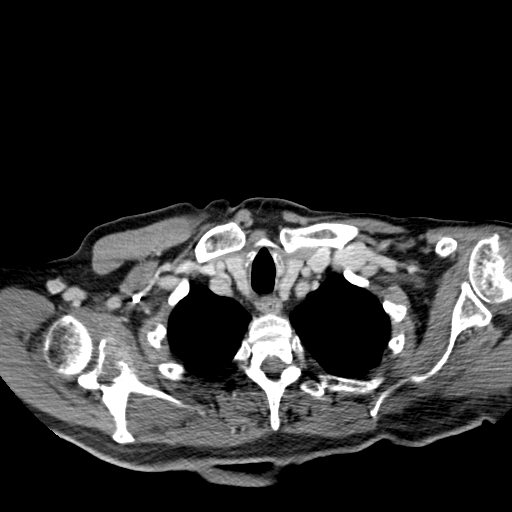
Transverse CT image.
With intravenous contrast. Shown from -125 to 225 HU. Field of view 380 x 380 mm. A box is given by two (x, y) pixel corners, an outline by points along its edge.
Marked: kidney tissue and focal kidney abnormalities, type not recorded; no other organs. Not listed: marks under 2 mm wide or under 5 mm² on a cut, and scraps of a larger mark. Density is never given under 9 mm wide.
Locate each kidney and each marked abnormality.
The slice lies above the level of the kidney, by about 25 cm; no kidney tissue is cut.